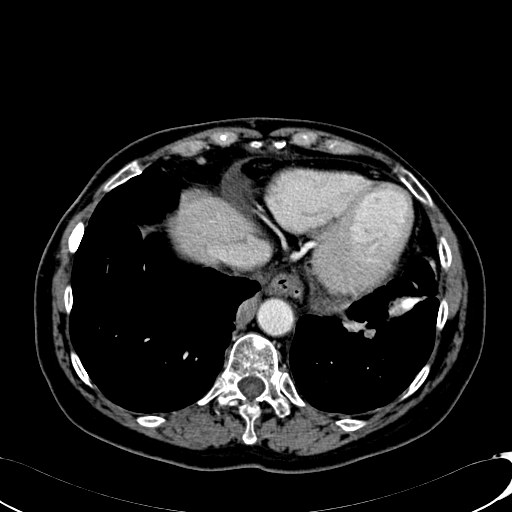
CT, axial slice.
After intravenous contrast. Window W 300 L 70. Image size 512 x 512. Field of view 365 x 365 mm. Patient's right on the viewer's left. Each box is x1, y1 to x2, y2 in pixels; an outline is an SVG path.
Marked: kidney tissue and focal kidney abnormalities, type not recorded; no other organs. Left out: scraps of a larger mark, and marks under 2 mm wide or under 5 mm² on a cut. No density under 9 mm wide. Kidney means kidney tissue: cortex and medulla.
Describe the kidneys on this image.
This slice is roughly 3 cm above the level of the kidneys and shows no kidney.